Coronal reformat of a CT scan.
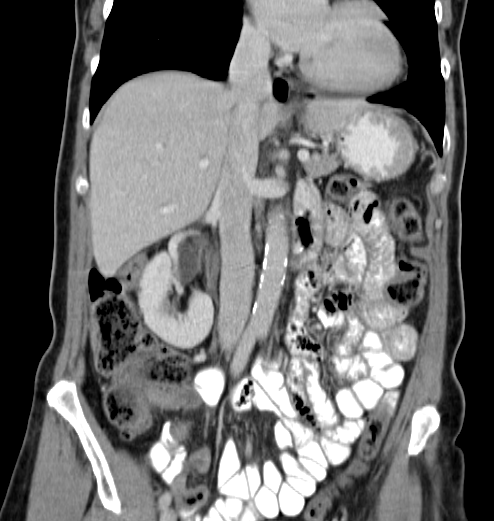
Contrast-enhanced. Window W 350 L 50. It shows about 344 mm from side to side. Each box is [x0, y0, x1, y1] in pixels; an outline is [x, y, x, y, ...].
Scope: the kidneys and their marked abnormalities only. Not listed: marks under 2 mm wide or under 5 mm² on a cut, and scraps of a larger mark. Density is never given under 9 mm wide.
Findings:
Right kidney tissue: outline [160, 252, 166, 252, 171, 255, 170, 273, 175, 280, 173, 282, 173, 287, 170, 292, 168, 299, 173, 312, 177, 318, 183, 317, 185, 315, 191, 299, 196, 292, 207, 294, 212, 298, 214, 316, 211, 328, 207, 336, 201, 342, 190, 348, 182, 348, 165, 342, 162, 338, 158, 336, 158, 333, 153, 331, 148, 325, 142, 313, 140, 306, 140, 284, 142, 271, 146, 264]. No left kidney on this image.
No abnormality is recorded in the right kidney on this cut.